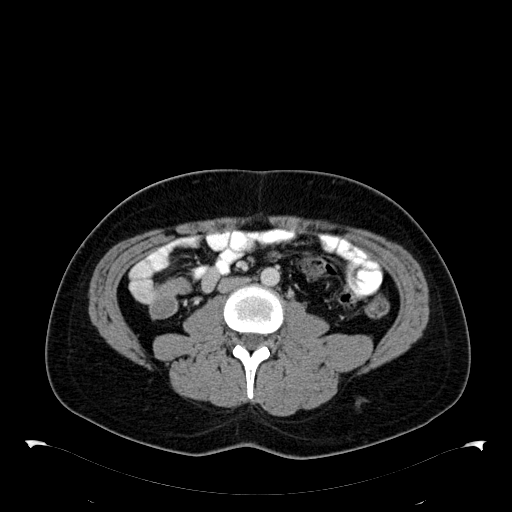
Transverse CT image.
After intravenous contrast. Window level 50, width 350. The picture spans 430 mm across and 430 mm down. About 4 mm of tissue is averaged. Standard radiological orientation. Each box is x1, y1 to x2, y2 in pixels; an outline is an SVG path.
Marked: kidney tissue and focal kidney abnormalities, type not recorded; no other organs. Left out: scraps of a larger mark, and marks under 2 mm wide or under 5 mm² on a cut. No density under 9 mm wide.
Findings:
No kidney is on this slice, which lies less than 3 cm below the level of the kidneys.